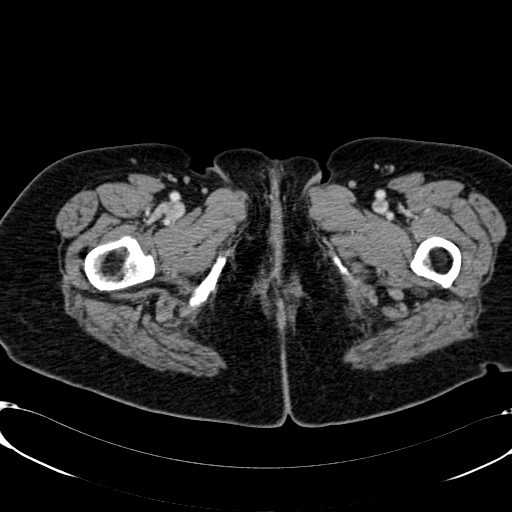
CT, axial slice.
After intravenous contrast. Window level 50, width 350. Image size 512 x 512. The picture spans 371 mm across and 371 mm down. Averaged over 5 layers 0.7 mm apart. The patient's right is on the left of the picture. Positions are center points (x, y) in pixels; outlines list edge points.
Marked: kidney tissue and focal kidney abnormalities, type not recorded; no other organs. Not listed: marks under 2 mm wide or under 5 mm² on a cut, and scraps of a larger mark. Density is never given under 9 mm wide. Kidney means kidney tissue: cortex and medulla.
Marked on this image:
No kidney is on this slice, which lies about 23 cm below the level of the kidneys.